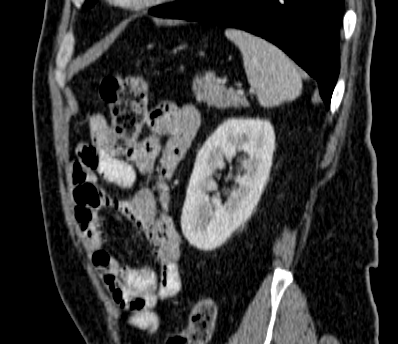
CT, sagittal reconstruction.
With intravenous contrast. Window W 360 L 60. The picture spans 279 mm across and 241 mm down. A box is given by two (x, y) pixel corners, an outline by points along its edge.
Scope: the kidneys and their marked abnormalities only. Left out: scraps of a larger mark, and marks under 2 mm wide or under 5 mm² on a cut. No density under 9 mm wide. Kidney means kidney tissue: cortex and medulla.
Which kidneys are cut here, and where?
The left renal parenchyma is at (179, 116)-(278, 252).
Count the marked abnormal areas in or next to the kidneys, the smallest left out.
None.
No focal abnormality is marked in the left kidney on this image.